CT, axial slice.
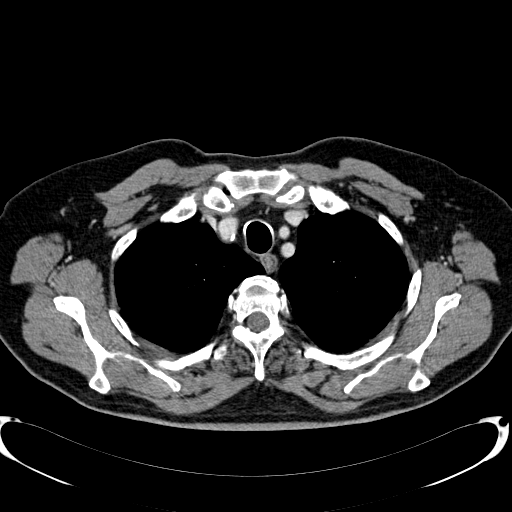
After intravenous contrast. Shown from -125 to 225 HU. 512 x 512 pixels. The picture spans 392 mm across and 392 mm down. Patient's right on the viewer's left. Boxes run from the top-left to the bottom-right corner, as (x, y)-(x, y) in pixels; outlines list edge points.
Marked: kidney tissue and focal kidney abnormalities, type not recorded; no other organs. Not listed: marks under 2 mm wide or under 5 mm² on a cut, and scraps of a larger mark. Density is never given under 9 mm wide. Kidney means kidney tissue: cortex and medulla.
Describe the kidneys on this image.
The slice lies above the level of the kidneys, by roughly 23 cm; no kidney tissue is cut.